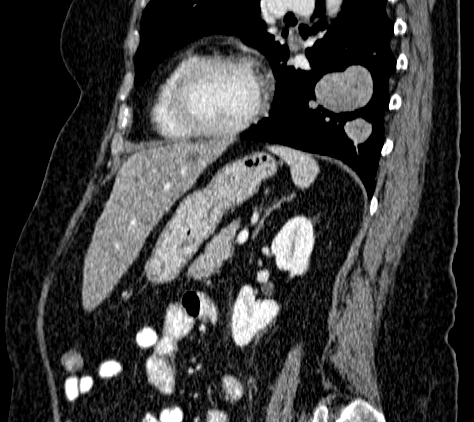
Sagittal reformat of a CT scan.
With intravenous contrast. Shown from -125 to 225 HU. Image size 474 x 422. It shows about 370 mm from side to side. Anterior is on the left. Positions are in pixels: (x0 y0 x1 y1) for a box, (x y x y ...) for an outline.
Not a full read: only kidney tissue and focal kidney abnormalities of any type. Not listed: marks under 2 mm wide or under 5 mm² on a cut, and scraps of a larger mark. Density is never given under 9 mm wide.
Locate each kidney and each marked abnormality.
Left kidney tissue: in two parts, outline (244 286 252 287 252 292 256 299 261 301 273 300 278 311 269 320 269 322 266 323 253 336 249 342 243 346 239 346 233 336 233 311 239 292) and outline (293 217 306 217 309 221 311 221 312 235 314 237 314 243 312 245 307 267 303 270 302 273 295 275 277 267 276 258 273 253 273 244 275 238 284 227 284 225).
The left kidney shows no marked focal abnormality here.